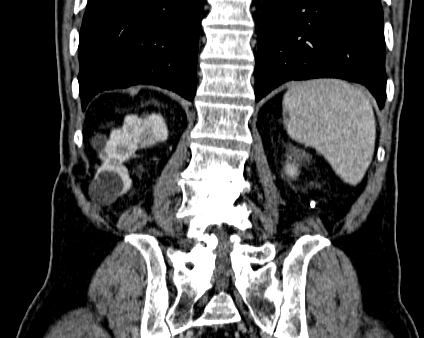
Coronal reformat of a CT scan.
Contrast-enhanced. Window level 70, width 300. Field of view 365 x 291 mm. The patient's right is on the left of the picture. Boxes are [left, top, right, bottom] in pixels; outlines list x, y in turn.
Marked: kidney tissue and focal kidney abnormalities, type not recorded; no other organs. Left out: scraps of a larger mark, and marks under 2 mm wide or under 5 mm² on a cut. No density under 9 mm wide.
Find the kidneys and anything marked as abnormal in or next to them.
Right kidney tissue: outline [155, 112, 162, 113, 166, 121, 168, 127, 167, 139, 165, 141, 159, 141, 155, 148, 146, 148, 144, 146, 141, 148, 131, 155, 129, 162, 123, 163, 128, 168, 131, 185, 125, 195, 120, 197, 119, 196, 124, 185, 121, 178, 113, 171, 102, 171, 96, 175, 97, 167, 103, 161, 101, 159, 97, 158, 99, 155, 104, 155, 106, 153, 104, 151, 107, 145, 108, 137, 111, 133, 112, 128, 118, 127, 124, 121, 123, 119, 126, 115, 132, 113, 140, 118, 145, 118, 149, 116, 150, 113]. Left kidney tissue: outline [295, 150, 301, 150, 303, 152, 307, 153, 310, 156, 308, 160, 304, 160, 302, 162, 298, 163, 298, 168, 301, 171, 301, 174, 296, 178, 292, 178, 285, 171, 284, 160, 286, 153, 292, 152].
The right kidney has an abnormality of 35 mm, lateral part, at [88, 170, 125, 206]; attenuation near 5 HU, close to water in density. 20 mm abnormality of the right kidney, lateral part, at [90, 131, 109, 156]; mean about 0 HU, near water density. Abnormality of the right kidney, at [140, 112, 151, 118].
The left kidney shows no marked abnormality here.